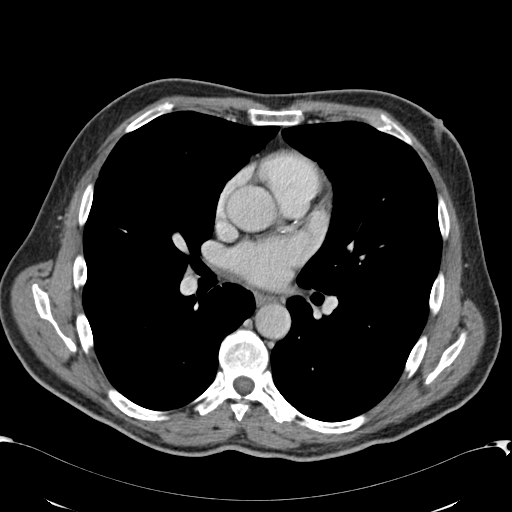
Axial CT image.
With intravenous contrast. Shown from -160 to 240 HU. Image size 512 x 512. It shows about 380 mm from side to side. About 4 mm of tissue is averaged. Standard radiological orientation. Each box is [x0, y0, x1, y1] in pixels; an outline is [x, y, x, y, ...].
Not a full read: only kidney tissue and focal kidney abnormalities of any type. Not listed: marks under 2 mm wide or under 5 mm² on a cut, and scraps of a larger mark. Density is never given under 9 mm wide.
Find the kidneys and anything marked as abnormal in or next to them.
This slice is about 11 cm above the level of the kidneys and shows no kidney.